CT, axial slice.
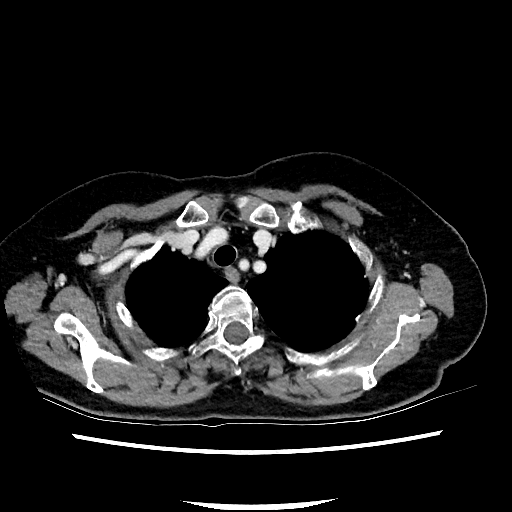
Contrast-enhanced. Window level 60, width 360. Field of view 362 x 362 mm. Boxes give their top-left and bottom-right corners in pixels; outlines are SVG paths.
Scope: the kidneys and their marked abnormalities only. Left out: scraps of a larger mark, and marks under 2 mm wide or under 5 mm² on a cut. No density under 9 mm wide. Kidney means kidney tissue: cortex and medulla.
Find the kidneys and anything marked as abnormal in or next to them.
This slice is about 24 cm above the level of the kidneys and shows no kidney.